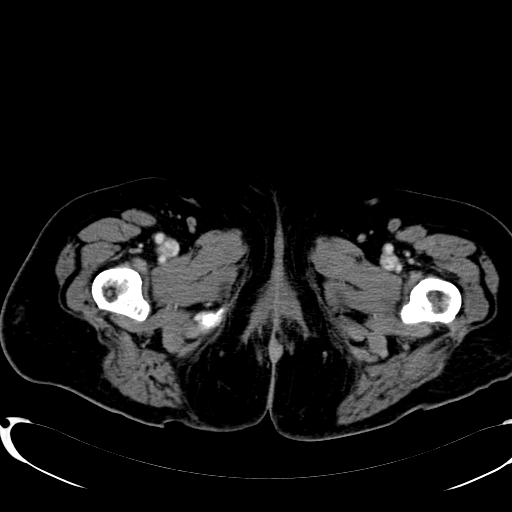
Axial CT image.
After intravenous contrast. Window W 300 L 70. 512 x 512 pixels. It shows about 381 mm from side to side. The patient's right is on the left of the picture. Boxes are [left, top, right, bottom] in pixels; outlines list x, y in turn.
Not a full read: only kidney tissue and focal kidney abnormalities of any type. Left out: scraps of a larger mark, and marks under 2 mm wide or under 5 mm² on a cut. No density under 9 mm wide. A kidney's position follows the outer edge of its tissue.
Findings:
The slice lies below the level of the kidneys, by about 22 cm; no kidney tissue is cut.